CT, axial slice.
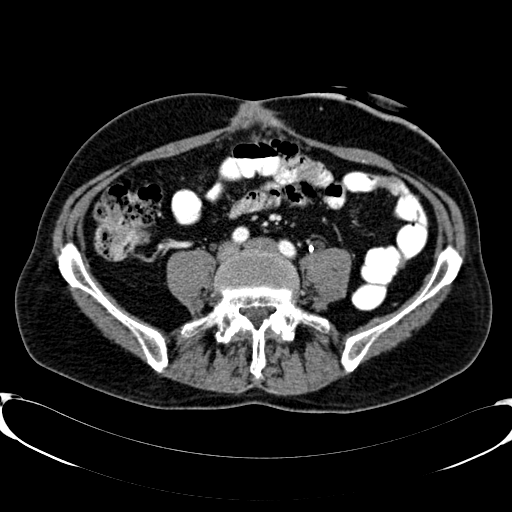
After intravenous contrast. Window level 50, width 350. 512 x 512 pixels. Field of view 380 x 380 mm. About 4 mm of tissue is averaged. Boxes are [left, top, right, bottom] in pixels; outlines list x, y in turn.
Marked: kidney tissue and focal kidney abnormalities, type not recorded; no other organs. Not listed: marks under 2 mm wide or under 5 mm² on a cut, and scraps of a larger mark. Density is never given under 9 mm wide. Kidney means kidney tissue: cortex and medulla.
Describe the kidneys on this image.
This slice is about 6 cm below the level of the kidneys and shows no kidney.